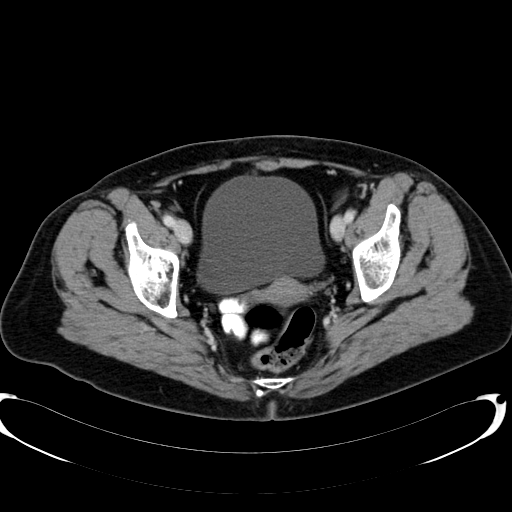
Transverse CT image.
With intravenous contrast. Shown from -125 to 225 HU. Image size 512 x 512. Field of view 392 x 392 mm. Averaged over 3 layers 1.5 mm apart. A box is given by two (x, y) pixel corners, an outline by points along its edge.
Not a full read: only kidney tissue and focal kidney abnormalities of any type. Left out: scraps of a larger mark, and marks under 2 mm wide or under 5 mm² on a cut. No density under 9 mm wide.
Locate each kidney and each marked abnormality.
No kidney is on this slice, which lies roughly 13 cm below the level of the kidneys.